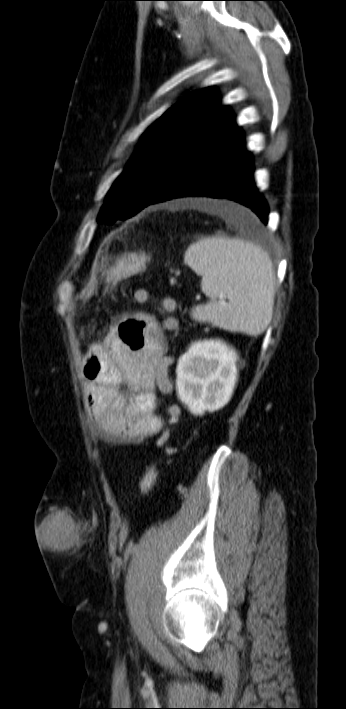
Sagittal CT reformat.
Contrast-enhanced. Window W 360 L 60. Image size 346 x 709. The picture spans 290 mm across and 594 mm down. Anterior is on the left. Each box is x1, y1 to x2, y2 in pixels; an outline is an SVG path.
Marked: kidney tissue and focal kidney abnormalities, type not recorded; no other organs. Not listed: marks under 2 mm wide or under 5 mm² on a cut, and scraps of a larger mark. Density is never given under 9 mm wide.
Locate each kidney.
Left kidney tissue: outline M210 339L221 340L233 349L239 356L235 364L236 367L239 369L238 379L236 381L233 394L230 397L229 401L222 408L213 412H206L202 415H195L191 413L179 399L176 385L177 365L181 355L187 350L192 343Z.
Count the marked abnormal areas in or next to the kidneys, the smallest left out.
One.
- 10 mm focal abnormality of the left kidney, posterior part, at x1=234 y1=357 x2=247 y2=370.